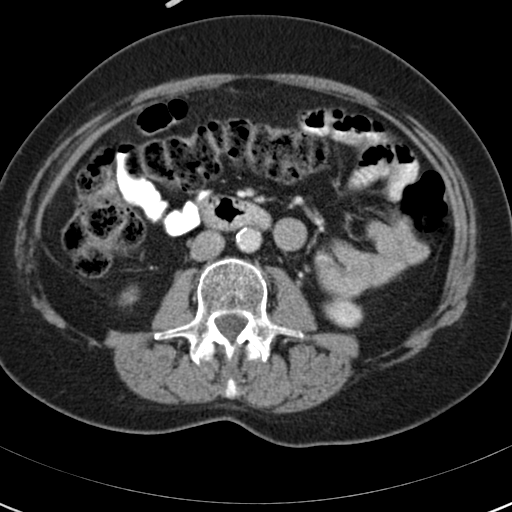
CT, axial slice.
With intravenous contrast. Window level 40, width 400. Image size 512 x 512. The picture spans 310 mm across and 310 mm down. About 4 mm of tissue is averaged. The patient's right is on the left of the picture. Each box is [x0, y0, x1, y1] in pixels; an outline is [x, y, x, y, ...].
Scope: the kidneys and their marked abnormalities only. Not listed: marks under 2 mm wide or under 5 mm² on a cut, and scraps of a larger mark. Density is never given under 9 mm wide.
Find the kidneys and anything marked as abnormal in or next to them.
Right kidney tissue: [121, 286, 139, 304]. Left kidney [322, 299, 363, 328]; the slice crosses its lower pole.
No focal abnormality is marked in either kidney on this image.